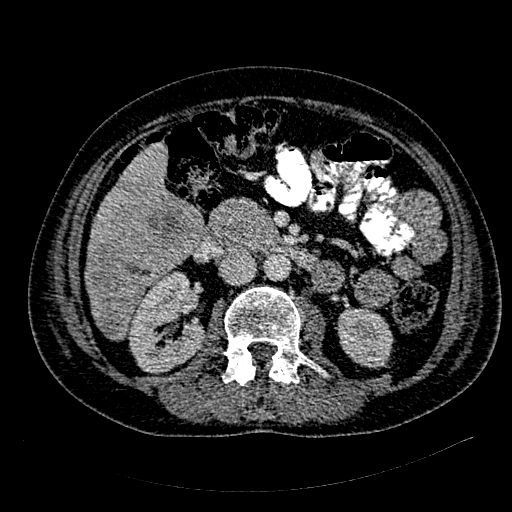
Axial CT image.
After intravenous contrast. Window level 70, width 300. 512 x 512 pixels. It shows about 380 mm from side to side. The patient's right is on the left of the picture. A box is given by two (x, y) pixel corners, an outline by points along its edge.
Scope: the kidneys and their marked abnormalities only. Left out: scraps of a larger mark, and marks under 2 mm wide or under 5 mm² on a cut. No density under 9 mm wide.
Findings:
The right renal parenchyma is at (127, 272)-(207, 375); the slice crosses its middle third. Left kidney tissue: (337, 309)-(396, 369), at the level of its lower third.
No focal abnormality is marked in either kidney on this image.